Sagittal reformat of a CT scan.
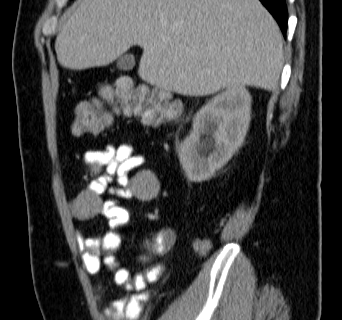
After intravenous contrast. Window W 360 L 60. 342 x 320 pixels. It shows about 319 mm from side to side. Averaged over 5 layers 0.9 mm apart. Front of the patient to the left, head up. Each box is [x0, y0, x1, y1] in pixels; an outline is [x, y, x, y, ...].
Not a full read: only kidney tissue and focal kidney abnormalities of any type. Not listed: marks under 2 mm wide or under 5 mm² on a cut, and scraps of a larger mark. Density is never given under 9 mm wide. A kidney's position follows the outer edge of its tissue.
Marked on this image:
Right kidney tissue: outline [234, 87, 242, 88, 247, 91, 251, 99, 251, 109, 249, 114, 247, 133, 246, 137, 244, 138, 245, 140, 243, 140, 240, 143, 240, 146, 235, 150, 224, 166, 208, 180, 204, 180, 201, 182, 193, 182, 191, 180, 188, 180, 182, 167, 179, 154, 193, 125, 194, 116, 212, 98, 223, 91].
No abnormality is recorded in the right kidney on this cut.